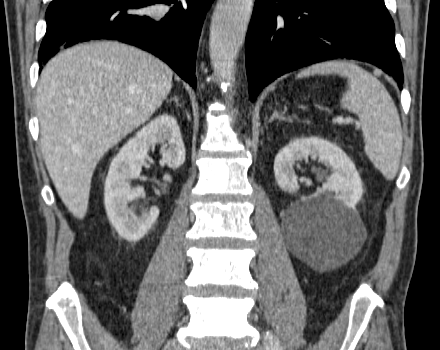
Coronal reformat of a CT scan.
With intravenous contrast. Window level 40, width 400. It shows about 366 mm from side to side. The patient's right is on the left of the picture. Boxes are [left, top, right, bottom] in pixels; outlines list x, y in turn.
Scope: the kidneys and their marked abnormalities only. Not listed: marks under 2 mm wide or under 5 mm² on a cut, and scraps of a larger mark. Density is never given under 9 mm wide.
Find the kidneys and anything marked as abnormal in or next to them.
Right kidney tissue: [102, 112, 188, 245]. Left kidney tissue: outline [308, 137, 319, 137, 321, 139, 327, 139, 336, 146, 341, 148, 353, 160, 360, 178, 363, 197, 357, 203, 358, 209, 349, 208, 338, 199, 334, 199, 331, 195, 327, 195, 327, 192, 325, 192, 318, 197, 312, 197, 327, 181, 332, 172, 331, 165, 328, 162, 322, 160, 317, 155, 309, 155, 304, 160, 296, 162, 293, 165, 293, 172, 299, 182, 297, 191, 294, 192, 290, 189, 281, 189, 279, 186, 277, 186, 274, 175, 274, 159, 288, 142, 296, 139, 306, 139].
The left kidney has an abnormality of 73 mm, outline [325, 191, 333, 191, 327, 194, 329, 195, 333, 195, 334, 198, 338, 198, 347, 206, 353, 209, 357, 209, 359, 211, 358, 213, 363, 220, 367, 236, 362, 249, 348, 263, 339, 269, 332, 270, 330, 272, 314, 272, 284, 245, 281, 229, 281, 216, 292, 202, 297, 202, 299, 200, 303, 200, 309, 197, 316, 197]; about 5 HU inside, near water density, hypodense to the adjacent parenchyma (105 HU). Abnormality of the left kidney, 8 mm, at [356, 197, 367, 207].
The right kidney shows no marked abnormality here.